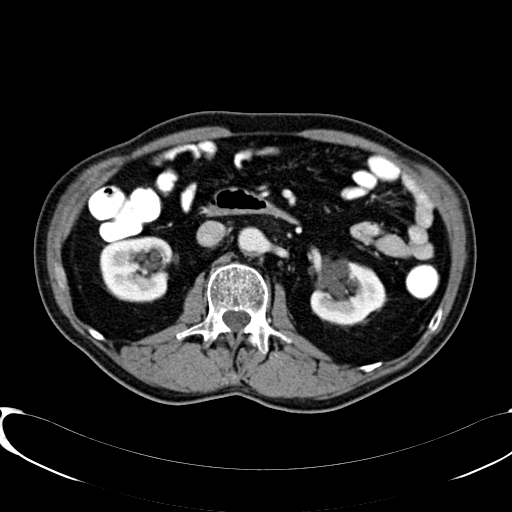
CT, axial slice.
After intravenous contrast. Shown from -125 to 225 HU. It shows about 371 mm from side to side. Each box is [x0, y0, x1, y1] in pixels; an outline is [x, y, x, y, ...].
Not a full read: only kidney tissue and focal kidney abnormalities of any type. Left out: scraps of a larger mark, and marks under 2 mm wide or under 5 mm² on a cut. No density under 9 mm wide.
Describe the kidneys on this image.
Right kidney tissue: [99, 235, 174, 304]. Left kidney [309, 260, 387, 326].
No focal lesion is recorded in either kidney on this cut.